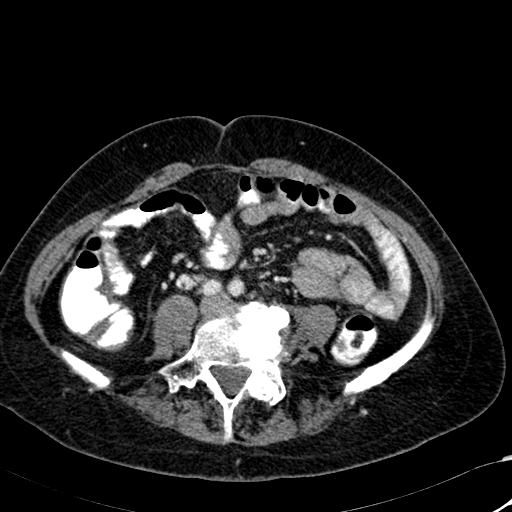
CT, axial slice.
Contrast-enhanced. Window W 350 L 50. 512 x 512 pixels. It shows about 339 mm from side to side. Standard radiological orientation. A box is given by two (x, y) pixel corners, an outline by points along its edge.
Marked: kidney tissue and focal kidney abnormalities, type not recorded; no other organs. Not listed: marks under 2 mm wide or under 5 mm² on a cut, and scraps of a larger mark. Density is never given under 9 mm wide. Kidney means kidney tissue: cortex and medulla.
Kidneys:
The slice lies below the level of the kidney, by about 3 cm; no kidney tissue is cut.